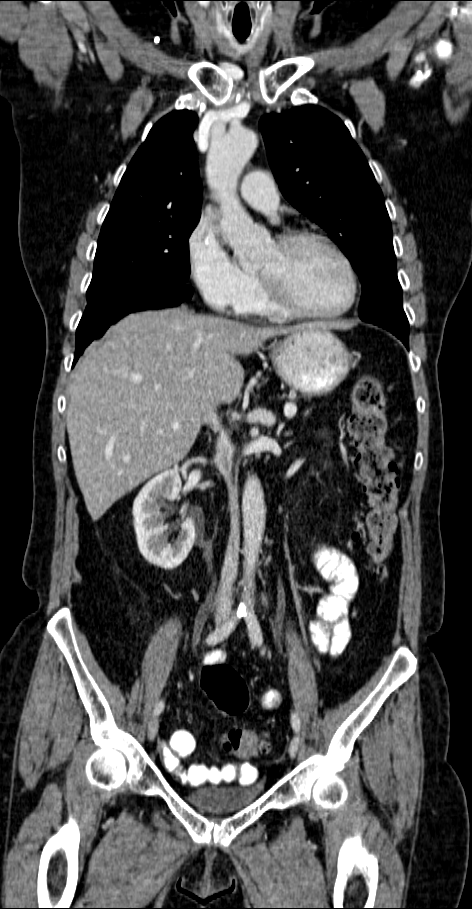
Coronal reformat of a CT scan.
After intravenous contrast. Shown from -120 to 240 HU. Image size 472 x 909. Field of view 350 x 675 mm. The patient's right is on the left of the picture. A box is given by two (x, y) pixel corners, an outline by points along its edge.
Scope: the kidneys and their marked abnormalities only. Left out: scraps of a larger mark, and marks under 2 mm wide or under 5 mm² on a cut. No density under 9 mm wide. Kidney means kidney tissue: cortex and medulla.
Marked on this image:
Right kidney tissue: (131, 467)-(198, 571). The left kidney is not seen on this cut.
The right kidney shows no marked focal lesion here.